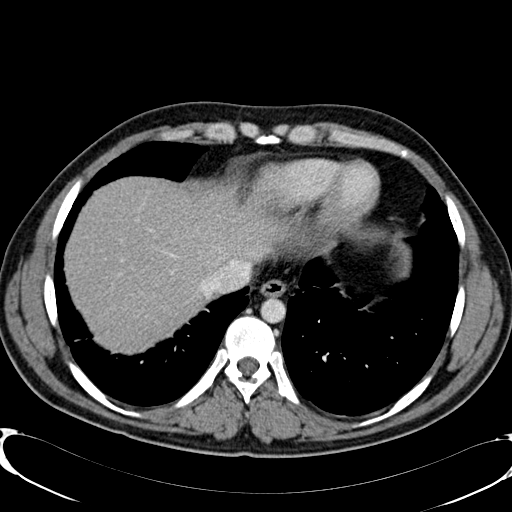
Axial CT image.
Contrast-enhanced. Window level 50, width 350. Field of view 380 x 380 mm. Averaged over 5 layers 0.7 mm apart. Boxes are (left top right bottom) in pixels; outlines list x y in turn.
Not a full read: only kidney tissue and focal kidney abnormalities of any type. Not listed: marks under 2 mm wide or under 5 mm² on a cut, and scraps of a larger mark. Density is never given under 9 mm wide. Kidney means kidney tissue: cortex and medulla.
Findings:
The slice lies above the level of the kidneys, by about 6 cm; no kidney tissue is cut.